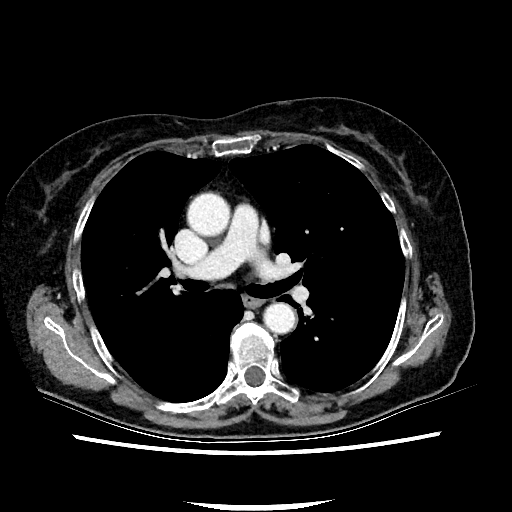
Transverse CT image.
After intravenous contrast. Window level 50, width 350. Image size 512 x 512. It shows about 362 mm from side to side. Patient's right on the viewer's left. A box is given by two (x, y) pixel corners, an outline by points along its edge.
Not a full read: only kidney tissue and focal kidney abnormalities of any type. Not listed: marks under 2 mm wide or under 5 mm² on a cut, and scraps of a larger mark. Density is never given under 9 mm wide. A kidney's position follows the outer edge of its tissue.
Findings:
No kidney is on this slice, which lies roughly 15 cm above the level of the kidneys.